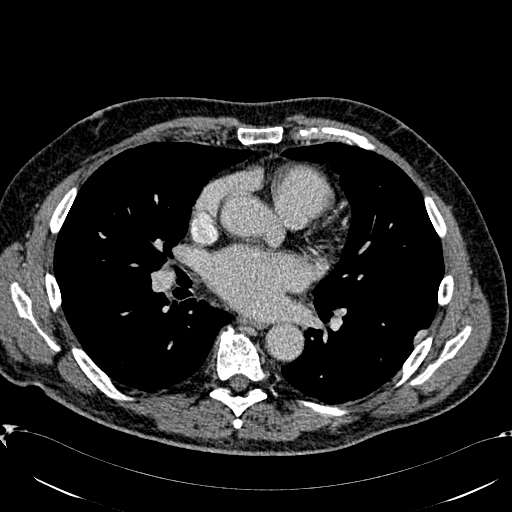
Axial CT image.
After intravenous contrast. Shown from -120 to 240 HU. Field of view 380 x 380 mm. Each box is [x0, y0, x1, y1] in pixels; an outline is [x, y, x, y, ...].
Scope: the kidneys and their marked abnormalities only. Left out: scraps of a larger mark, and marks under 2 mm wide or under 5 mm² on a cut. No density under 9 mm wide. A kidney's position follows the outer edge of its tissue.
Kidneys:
No kidney is on this slice, which lies about 14 cm above the level of the kidney.